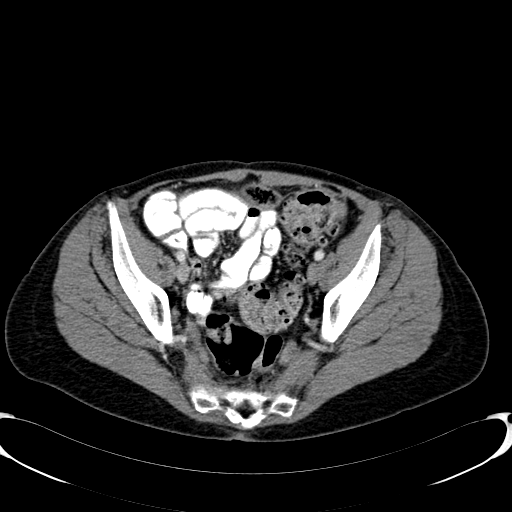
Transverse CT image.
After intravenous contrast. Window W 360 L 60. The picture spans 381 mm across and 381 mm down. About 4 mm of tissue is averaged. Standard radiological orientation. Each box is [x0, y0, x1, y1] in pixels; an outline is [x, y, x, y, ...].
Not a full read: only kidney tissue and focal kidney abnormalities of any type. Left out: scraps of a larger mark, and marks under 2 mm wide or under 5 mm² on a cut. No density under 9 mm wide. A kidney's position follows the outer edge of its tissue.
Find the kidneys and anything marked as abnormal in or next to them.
No kidney is on this slice, which lies about 12 cm below the level of the kidneys.